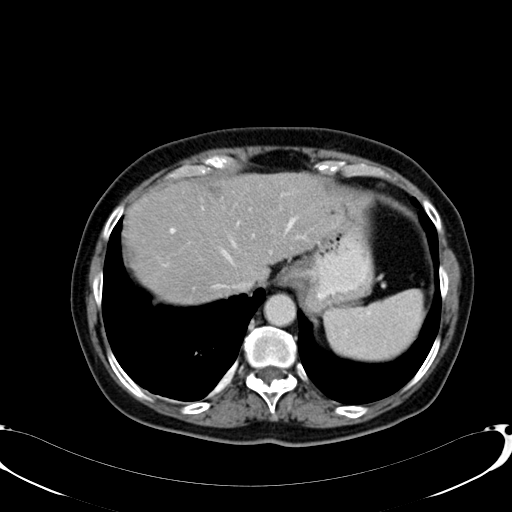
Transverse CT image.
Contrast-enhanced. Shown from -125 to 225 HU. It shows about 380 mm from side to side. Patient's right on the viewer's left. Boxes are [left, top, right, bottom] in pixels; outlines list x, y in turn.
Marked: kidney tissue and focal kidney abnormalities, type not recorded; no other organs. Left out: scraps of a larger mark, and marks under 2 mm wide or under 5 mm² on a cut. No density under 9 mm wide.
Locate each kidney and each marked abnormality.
The slice lies above the level of the kidneys, by roughly 4 cm; no kidney tissue is cut.